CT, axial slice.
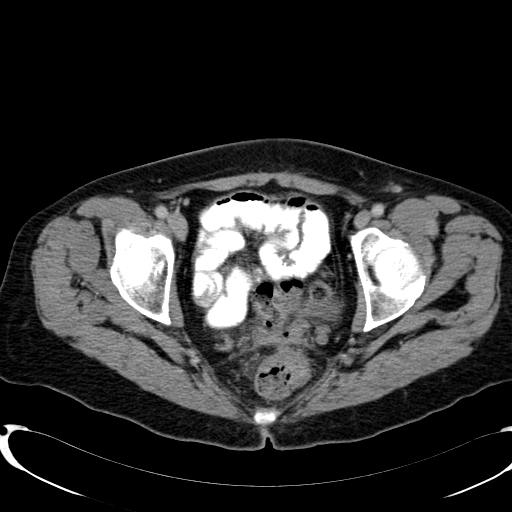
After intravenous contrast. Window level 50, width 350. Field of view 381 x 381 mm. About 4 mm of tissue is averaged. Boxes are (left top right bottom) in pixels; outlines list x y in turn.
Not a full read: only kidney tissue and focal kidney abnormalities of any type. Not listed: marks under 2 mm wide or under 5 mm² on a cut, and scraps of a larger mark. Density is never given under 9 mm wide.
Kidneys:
This slice is roughly 14 cm below the level of the kidneys and shows no kidney.